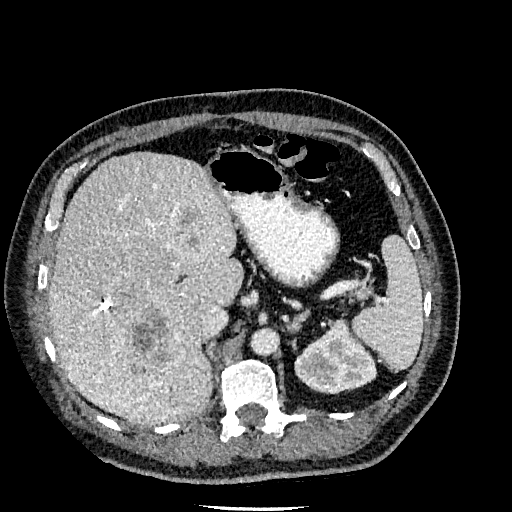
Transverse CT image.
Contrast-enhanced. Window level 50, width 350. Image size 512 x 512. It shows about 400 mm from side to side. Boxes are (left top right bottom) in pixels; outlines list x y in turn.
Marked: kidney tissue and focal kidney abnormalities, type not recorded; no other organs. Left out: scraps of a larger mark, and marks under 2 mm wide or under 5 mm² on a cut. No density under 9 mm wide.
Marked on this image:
No right kidney on this image. The left renal parenchyma is at (293 320 378 395); the slice crosses its upper pole.
No abnormality is recorded in the left kidney on this cut.